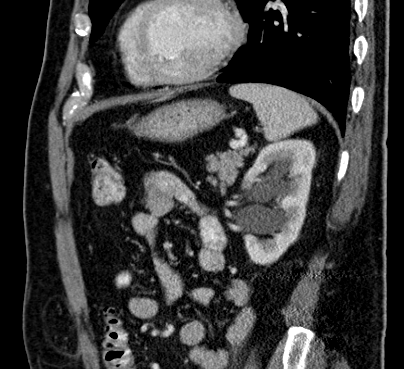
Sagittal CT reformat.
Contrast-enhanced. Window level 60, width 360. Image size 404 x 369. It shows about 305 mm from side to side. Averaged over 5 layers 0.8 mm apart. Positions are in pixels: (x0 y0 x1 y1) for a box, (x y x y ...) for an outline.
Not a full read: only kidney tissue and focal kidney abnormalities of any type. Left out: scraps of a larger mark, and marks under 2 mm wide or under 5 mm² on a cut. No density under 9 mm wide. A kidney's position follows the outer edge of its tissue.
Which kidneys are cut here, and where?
The left renal parenchyma is at (243 137 318 267).
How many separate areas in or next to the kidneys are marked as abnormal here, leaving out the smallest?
None.
The left kidney shows no marked focal abnormality here.